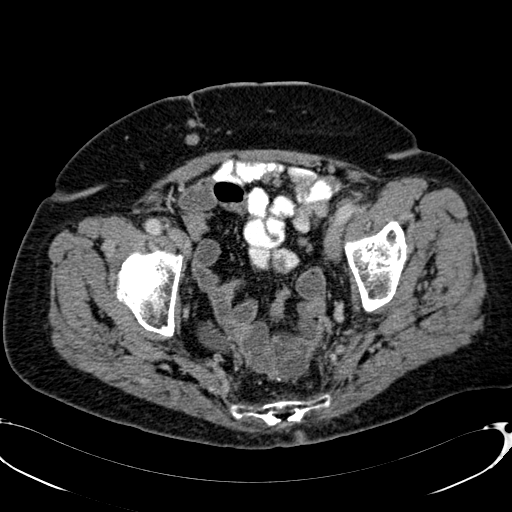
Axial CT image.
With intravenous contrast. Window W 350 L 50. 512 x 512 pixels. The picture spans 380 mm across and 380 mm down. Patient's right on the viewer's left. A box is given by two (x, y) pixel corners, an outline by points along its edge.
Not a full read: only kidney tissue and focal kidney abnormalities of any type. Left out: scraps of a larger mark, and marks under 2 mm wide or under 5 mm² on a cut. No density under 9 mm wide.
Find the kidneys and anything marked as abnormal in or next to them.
This slice is roughly 9 cm below the level of the kidneys and shows no kidney.